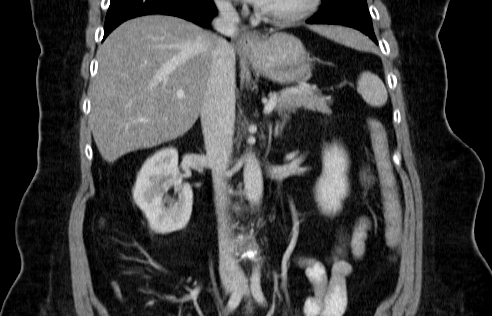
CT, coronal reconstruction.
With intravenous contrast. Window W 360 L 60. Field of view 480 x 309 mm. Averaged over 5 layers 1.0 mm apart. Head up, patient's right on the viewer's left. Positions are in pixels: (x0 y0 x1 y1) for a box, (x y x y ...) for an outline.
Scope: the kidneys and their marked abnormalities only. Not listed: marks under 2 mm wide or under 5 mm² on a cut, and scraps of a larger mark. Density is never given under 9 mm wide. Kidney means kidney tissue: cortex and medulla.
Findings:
Right kidney (132 146 195 235). The left renal parenchyma is at (315 144 349 214).
No focal abnormality is marked in either kidney on this image.